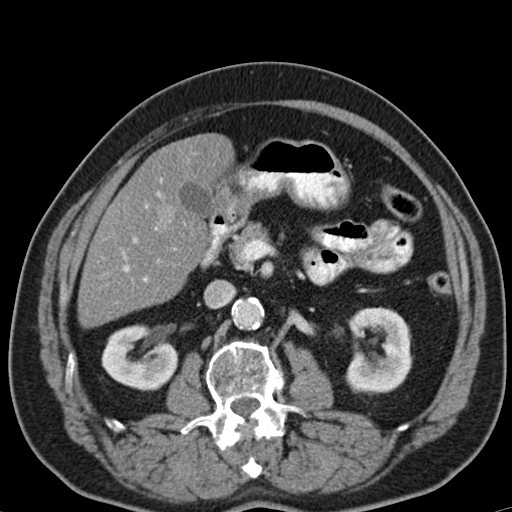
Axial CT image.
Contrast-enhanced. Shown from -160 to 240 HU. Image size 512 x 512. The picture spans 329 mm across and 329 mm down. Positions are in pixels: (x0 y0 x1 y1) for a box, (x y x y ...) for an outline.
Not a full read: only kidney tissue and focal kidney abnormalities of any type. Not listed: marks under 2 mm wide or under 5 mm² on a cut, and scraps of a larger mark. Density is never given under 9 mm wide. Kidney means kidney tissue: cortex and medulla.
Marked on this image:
The right renal parenchyma is at (101 324 180 391). Left kidney tissue: (345 306 412 394).
No focal abnormality is marked in either kidney on this image.